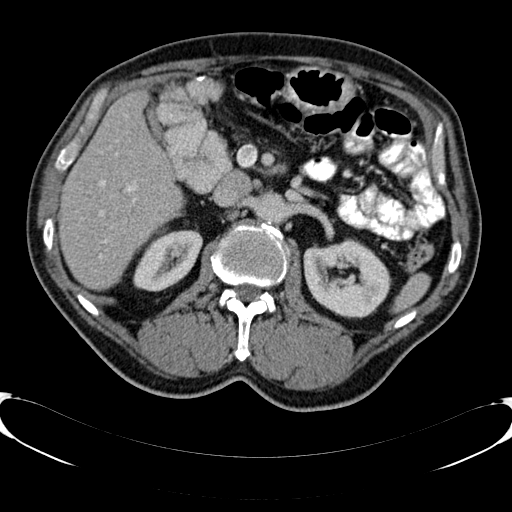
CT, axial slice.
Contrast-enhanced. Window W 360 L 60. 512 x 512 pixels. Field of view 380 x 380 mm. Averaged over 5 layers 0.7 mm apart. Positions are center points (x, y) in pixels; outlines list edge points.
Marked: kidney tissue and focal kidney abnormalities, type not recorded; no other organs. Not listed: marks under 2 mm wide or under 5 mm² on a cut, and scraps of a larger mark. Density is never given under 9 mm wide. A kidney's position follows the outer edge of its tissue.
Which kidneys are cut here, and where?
Right kidney tissue: outline (177, 231) (196, 231) (199, 234) (197, 235) (199, 237) (201, 235) (202, 248) (199, 251) (199, 255) (196, 259) (194, 266) (184, 278) (168, 288) (159, 291) (149, 291) (143, 289) (143, 287) (136, 283) (136, 271) (143, 261) (146, 252) (160, 235) (169, 232) (175, 233), at the level of its upper pole. Left kidney tissue: outline (347, 239) (358, 242) (376, 254) (380, 259) (381, 263) (388, 271) (390, 280) (389, 293) (377, 308) (366, 317) (345, 317) (339, 313) (335, 313) (332, 310) (320, 305) (313, 298) (309, 290) (308, 284) (306, 282) (304, 271) (304, 255) (307, 249) (328, 248) (329, 245) (341, 244).
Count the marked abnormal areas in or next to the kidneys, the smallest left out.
None.
No focal abnormality is marked in either kidney on this image.